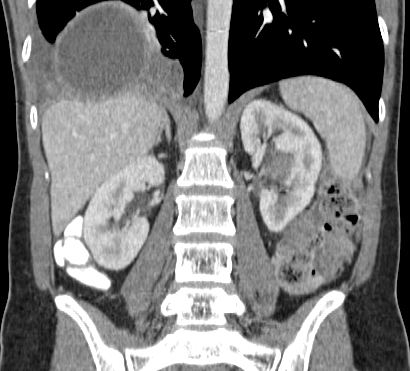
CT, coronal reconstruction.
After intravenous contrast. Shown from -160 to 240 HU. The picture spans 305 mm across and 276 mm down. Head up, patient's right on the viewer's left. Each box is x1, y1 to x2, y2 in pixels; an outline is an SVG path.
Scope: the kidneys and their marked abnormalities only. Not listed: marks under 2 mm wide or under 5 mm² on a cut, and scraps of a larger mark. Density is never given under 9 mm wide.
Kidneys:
Right kidney x1=81 y1=157 x2=166 y2=272. Left kidney tissue: outline M257 99H265L300 117L305 121L311 131L316 137L315 138L321 149V165L319 168L318 177L315 182V189L313 191L311 200L307 206L290 220L280 232H271L267 228L263 220L260 210L261 192L265 189L277 192L279 197L276 202H280L282 194L287 193L288 191L286 186L279 180L284 179L285 178L283 176L289 174L292 163L294 161V157L291 153H284L282 155L273 156L270 153H267L265 155H249L242 141L240 121L245 110V107L252 101H255Z.
The left kidney has an abnormality of 25 x 19 mm, at x1=263 y1=152 x2=295 y2=180; attenuation near 60 HU, darker than the nearby kidney tissue (about 135 HU). 50 x 25 mm abnormality of the left kidney, lateral part, outline M312 206H316L315 208L317 210L315 214L312 215H313L324 216L326 218H337L339 220H346L337 222L335 224H320L313 229V233L307 237L305 244H302L300 246H284L283 238L285 236H284L286 232L285 226L287 222L290 220H296L298 218L297 216H299L302 213L303 208L307 210Z; about 50 HU inside, hypodense to the adjacent parenchyma (150 HU).
The right kidney shows no marked abnormality here.
Summary: two separate marked areas; the largest, on the left, measures 50 x 25 mm.